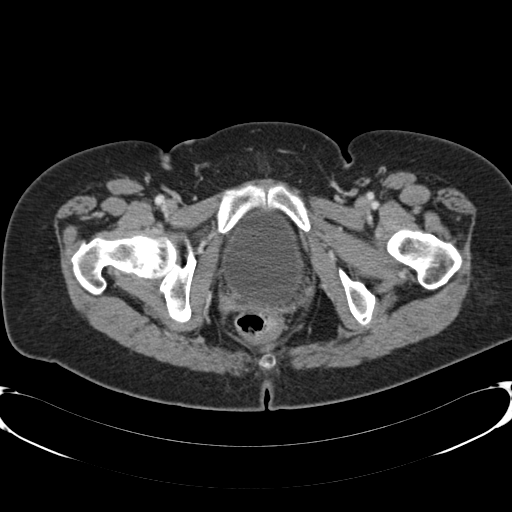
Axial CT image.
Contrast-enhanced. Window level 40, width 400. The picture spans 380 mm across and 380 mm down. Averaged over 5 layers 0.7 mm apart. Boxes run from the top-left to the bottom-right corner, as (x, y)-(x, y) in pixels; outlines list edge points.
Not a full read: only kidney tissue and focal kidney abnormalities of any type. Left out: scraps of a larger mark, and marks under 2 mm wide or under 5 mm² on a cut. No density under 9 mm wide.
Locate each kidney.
This slice is about 17 cm below the level of the kidney and shows no kidney.
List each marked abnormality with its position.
None.